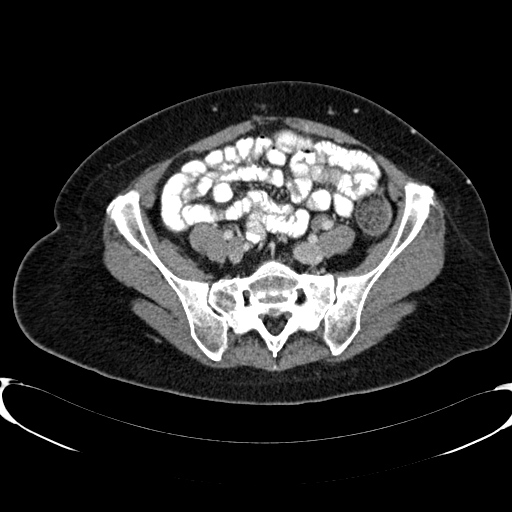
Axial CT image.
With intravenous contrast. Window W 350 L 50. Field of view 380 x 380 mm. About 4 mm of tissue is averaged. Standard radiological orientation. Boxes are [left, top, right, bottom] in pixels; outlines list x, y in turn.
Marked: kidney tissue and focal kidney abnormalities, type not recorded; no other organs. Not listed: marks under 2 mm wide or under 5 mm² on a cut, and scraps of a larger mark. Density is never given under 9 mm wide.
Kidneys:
The slice lies below the level of the kidneys, by roughly 7 cm; no kidney tissue is cut.